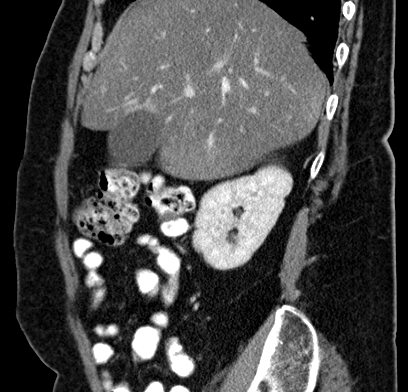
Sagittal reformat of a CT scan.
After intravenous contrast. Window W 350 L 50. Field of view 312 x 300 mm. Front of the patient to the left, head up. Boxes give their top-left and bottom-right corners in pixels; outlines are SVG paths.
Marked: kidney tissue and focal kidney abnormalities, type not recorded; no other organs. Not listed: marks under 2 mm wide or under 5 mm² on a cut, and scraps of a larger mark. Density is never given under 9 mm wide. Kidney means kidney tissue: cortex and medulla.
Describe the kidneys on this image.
The right renal parenchyma is at x1=191 y1=164 x2=295 y2=272.
No focal abnormality is marked in the right kidney on this image.